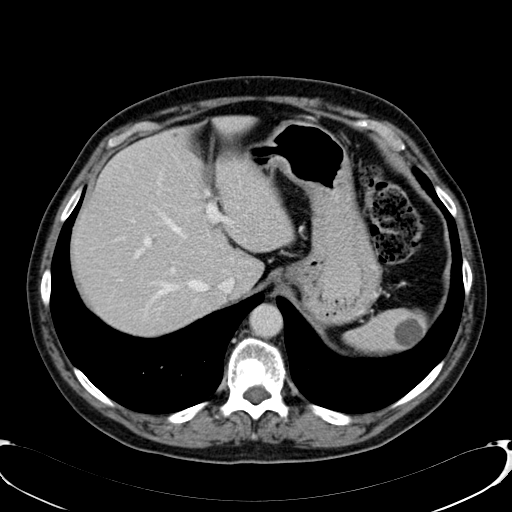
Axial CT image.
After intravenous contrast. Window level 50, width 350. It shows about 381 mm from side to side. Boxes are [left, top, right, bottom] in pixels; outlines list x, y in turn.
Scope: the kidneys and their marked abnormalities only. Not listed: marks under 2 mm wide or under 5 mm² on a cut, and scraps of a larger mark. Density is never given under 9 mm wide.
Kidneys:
The slice lies above the level of the kidneys, by roughly 5 cm; no kidney tissue is cut.